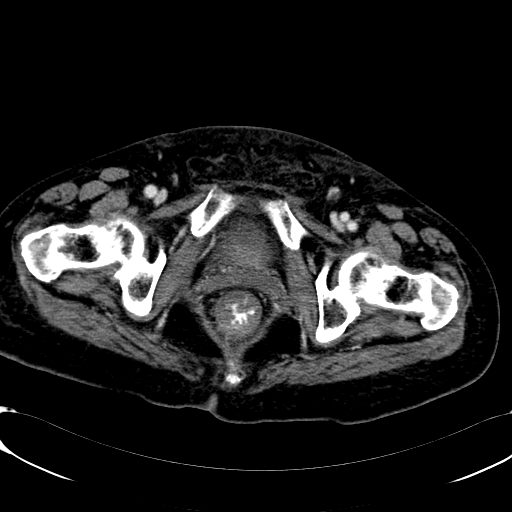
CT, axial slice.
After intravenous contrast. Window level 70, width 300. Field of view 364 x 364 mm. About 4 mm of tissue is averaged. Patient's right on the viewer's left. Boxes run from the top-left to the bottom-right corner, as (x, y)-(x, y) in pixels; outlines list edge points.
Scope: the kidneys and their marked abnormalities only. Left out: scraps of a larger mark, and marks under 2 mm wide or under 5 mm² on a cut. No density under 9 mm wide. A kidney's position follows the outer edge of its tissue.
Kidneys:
The slice lies below the level of the kidneys, by roughly 17 cm; no kidney tissue is cut.